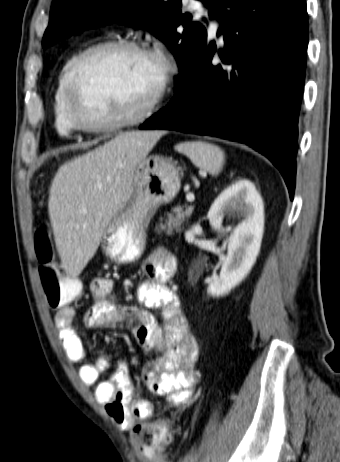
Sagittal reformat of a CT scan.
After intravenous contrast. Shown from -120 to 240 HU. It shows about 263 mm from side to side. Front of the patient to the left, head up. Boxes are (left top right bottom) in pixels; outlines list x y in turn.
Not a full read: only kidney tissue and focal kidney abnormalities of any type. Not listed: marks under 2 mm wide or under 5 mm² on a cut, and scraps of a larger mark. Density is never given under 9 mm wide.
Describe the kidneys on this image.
Left kidney tissue: (205 176 266 299).
The left kidney shows no marked focal lesion here.